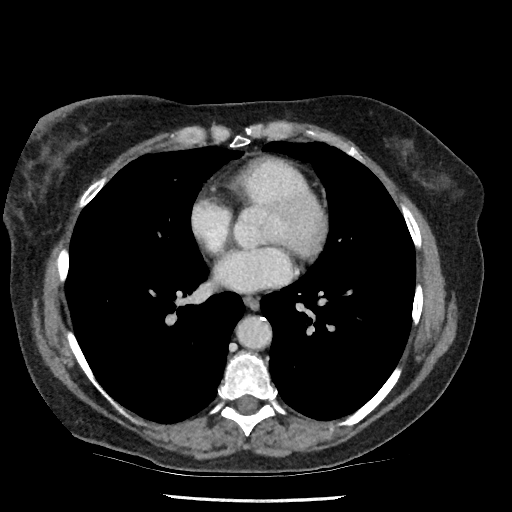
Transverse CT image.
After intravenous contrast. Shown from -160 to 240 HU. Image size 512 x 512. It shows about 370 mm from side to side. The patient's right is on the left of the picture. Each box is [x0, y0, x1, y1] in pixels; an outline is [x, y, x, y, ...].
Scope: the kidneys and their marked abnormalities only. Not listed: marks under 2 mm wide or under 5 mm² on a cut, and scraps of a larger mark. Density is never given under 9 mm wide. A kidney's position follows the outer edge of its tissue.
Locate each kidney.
No kidney is on this slice, which lies about 11 cm above the level of the kidneys.
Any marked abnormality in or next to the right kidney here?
No.
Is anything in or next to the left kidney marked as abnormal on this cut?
No.